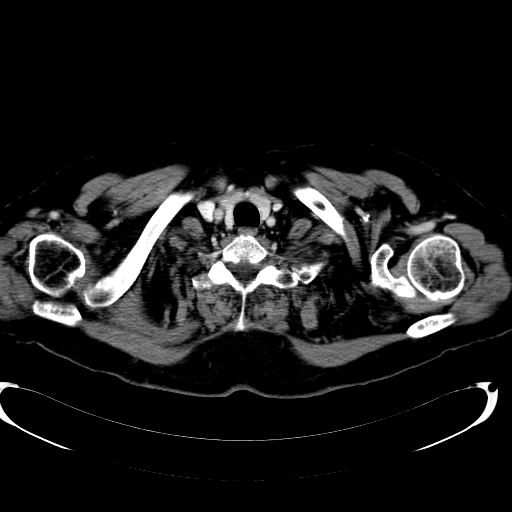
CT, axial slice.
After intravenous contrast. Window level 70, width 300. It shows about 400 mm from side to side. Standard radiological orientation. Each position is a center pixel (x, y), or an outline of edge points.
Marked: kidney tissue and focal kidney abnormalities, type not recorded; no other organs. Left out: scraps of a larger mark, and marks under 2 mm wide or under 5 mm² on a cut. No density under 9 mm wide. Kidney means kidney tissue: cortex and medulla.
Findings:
The slice lies above the level of the kidneys, by roughly 30 cm; no kidney tissue is cut.